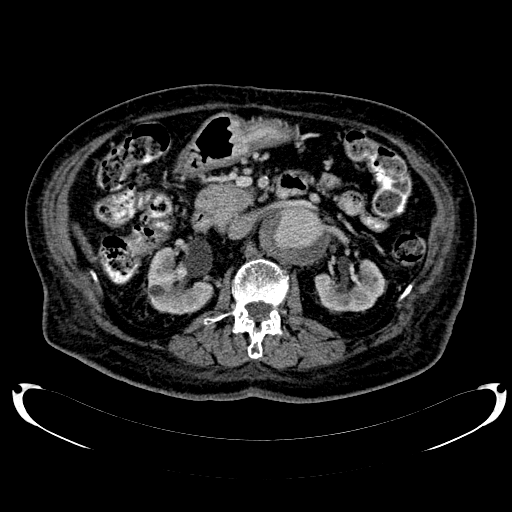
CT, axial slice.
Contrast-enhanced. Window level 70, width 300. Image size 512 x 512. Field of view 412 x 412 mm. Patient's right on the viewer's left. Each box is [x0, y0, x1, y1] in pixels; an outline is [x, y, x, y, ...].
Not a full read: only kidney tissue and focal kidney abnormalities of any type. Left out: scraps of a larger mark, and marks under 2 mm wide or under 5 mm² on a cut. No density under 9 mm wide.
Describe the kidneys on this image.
Right kidney tissue: outline [169, 247, 175, 256, 173, 269, 176, 274, 175, 286, 177, 288, 185, 289, 191, 287, 196, 282, 200, 281, 208, 282, 213, 287, 213, 295, 210, 300, 202, 308, 193, 313, 173, 314, 161, 311, 154, 307, 148, 298, 149, 295, 157, 299, 164, 296, 166, 291, 162, 286, 155, 284, 148, 287, 148, 272, 153, 257, 162, 249], cut through its interpolar region. The left renal parenchyma is at [312, 258, 387, 314]; the slice crosses its interpolar region.
| Finding and side | Description | Size on this cut | Attenuation | Position |
|---|---|---|---|---|
| lesion, right kidney | lateral part | 14 x 12 mm | mean about 10 HU, near water density | [147, 283, 167, 300] |
| lesion, left kidney | smaller than 5 mm in this plane | - | - | [372, 276, 379, 283] |